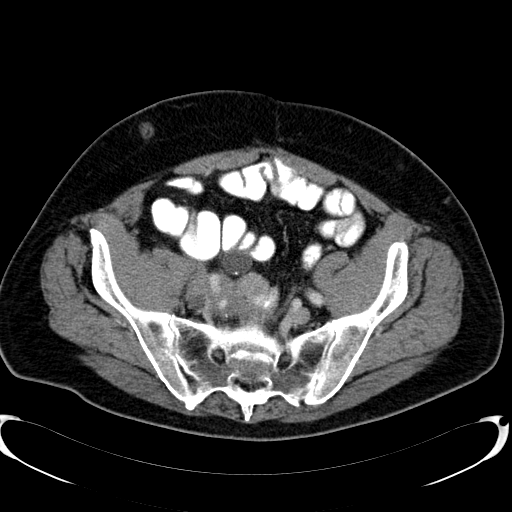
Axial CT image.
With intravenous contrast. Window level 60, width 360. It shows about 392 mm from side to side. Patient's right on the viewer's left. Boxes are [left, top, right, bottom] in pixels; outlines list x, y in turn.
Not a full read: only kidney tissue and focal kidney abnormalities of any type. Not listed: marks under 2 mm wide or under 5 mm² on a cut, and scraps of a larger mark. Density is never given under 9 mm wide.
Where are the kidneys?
No kidney is on this slice, which lies about 7 cm below the level of the kidneys.
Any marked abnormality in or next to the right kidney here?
No.
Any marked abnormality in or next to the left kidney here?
No.